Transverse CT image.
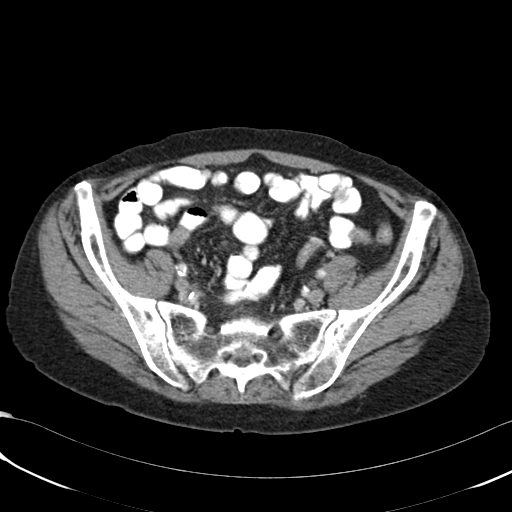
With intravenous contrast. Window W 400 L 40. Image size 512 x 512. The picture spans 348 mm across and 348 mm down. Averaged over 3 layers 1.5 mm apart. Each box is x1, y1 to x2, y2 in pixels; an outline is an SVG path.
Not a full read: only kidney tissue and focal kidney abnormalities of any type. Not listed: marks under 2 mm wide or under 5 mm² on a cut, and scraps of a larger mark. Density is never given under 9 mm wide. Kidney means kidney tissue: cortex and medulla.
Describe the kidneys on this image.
No kidney is on this slice, which lies about 8 cm below the level of the kidneys.